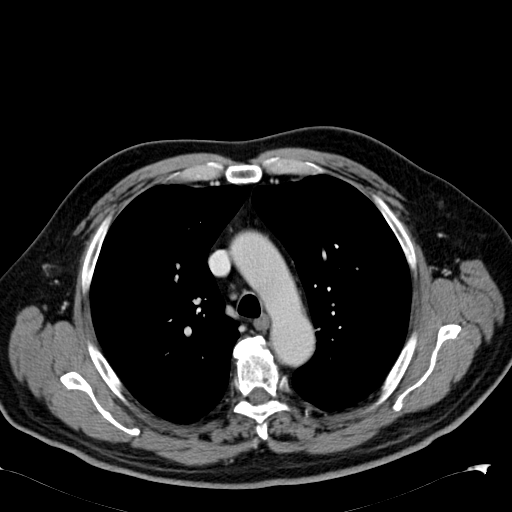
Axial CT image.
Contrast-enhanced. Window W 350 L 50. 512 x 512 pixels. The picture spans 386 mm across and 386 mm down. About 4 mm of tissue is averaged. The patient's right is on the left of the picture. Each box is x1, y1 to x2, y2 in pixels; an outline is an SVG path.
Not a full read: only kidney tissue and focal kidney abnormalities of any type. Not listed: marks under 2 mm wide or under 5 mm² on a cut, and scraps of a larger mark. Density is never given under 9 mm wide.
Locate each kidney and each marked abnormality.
No kidney is on this slice, which lies roughly 23 cm above the level of the kidney.